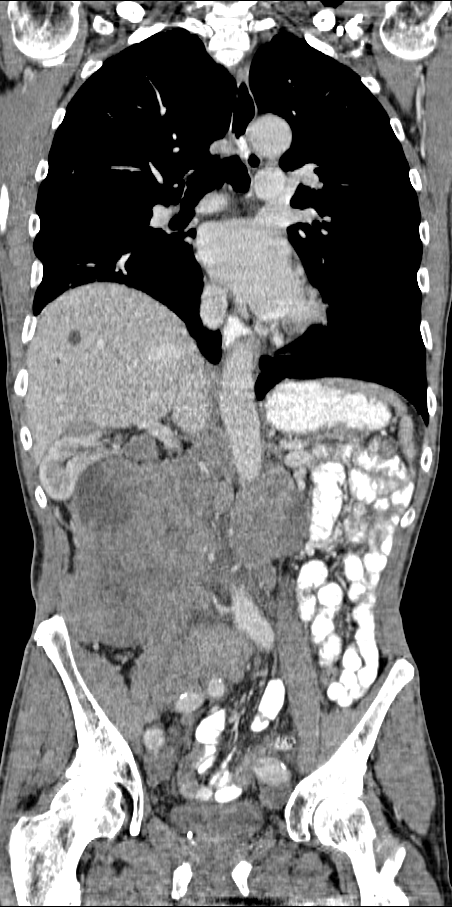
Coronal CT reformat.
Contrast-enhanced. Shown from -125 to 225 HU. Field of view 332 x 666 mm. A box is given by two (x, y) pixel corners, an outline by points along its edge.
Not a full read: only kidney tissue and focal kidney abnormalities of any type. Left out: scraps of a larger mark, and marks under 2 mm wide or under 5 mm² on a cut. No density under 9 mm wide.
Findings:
Right kidney tissue: outline (74, 425) (97, 425) (97, 429) (101, 433) (101, 440) (107, 446) (107, 457) (97, 462) (91, 468) (83, 472) (77, 483) (76, 490) (73, 493) (73, 496) (69, 500) (58, 502) (53, 500) (46, 492) (38, 472) (40, 469) (40, 464) (46, 456) (48, 450) (56, 441) (61, 439) (68, 432) (70, 427). The left kidney is not seen on this cut.
No focal abnormality is marked in the right kidney on this image.